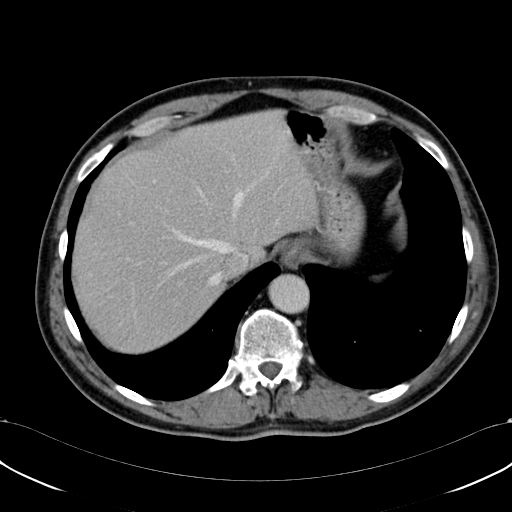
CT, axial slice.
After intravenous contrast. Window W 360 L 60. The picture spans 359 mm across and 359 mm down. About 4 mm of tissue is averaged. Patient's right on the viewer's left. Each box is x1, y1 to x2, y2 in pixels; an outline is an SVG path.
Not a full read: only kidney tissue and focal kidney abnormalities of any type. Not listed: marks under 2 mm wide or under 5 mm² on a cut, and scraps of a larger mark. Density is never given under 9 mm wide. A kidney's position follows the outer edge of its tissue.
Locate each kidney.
This slice is roughly 5 cm above the level of the kidneys and shows no kidney.
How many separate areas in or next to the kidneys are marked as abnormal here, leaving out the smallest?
None.